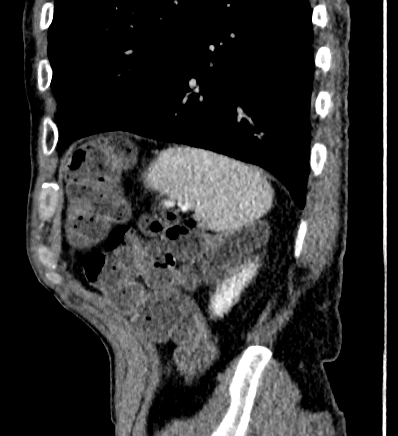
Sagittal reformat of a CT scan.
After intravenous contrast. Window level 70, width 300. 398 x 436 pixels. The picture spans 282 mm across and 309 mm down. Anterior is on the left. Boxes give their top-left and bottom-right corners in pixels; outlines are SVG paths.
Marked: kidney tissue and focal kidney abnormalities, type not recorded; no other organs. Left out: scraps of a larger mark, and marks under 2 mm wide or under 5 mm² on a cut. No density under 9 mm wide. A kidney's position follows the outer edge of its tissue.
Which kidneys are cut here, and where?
The left renal parenchyma is at x1=207 y1=261 x2=260 y2=320.
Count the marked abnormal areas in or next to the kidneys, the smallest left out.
None.
No lesion is recorded in the left kidney on this cut.